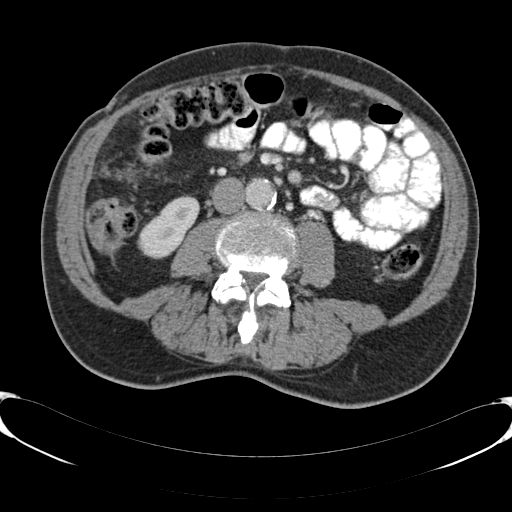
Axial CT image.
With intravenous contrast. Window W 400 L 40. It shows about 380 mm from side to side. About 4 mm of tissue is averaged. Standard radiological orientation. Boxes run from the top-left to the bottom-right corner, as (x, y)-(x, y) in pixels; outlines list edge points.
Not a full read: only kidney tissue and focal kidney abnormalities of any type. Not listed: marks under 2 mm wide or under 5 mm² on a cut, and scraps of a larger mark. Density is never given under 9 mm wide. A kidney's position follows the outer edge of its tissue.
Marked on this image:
Right kidney tissue: (139, 194)-(202, 259), cut through its lower third. The left kidney ends at about this level.
No focal abnormality is marked in the right kidney on this image.